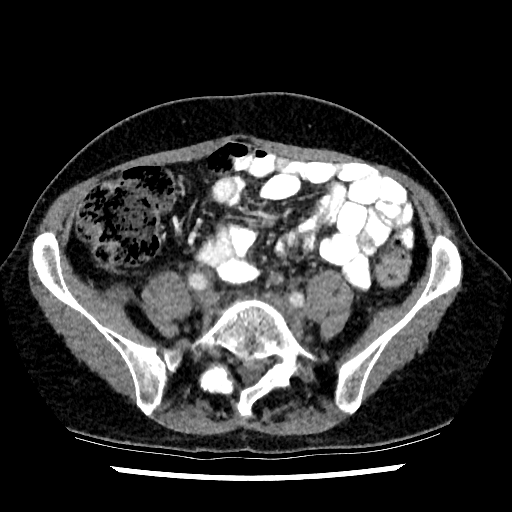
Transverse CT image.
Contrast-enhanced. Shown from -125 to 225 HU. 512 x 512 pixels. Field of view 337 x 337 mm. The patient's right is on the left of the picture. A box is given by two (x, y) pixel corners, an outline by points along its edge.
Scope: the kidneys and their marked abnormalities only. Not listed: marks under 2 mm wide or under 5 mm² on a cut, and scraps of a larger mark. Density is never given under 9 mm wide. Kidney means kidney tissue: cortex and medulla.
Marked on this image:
The slice lies below the level of the kidneys, by roughly 5 cm; no kidney tissue is cut.